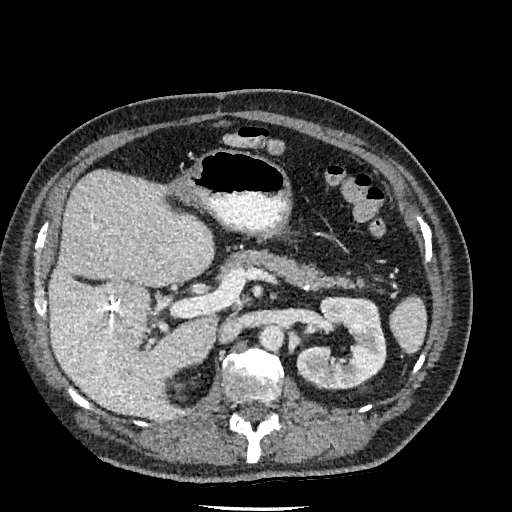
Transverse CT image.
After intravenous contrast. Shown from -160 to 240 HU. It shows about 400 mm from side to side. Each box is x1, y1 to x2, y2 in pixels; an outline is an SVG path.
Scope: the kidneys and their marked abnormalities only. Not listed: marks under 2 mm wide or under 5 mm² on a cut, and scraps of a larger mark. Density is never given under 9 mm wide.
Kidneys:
The right kidney is absent. Left kidney tissue: outline M333 298L365 299L371 302L378 310L382 336L385 342V357L380 369L360 385L345 388L321 387L305 378L299 369L298 363L300 355L308 350L318 347L330 349L328 363L331 366H346L351 360L353 347L357 342L355 336L350 328L345 326L343 321L336 323L328 320L322 309L323 301Z.
No abnormality is recorded in the left kidney on this cut.